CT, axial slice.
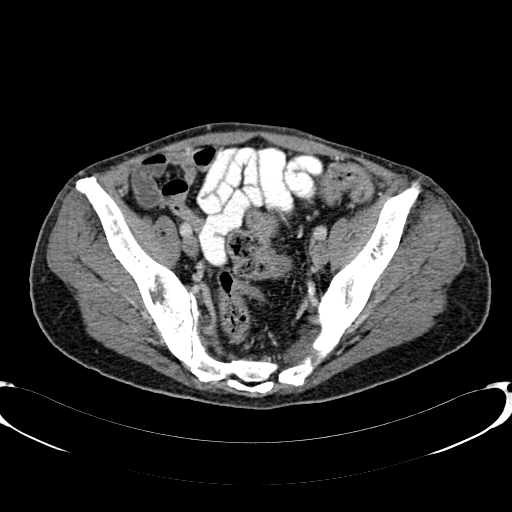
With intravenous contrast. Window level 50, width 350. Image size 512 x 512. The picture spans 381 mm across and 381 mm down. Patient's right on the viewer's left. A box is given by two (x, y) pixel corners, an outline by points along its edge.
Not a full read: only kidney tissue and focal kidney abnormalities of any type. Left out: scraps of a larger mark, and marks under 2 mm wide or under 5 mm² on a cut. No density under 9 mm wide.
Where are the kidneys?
No kidney is on this slice, which lies about 13 cm below the level of the kidneys.
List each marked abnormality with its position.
None.